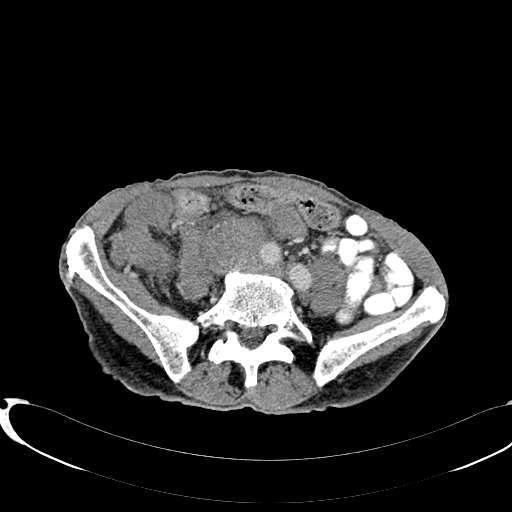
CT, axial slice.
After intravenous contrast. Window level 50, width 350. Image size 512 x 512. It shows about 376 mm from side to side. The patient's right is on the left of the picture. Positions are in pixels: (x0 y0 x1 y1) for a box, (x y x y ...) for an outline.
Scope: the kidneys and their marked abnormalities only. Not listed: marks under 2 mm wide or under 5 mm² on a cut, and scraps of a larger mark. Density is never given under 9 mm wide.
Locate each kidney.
The slice lies below the level of the kidneys, by about 6 cm; no kidney tissue is cut.
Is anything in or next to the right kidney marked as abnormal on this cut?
No.
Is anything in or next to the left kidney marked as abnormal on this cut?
No.